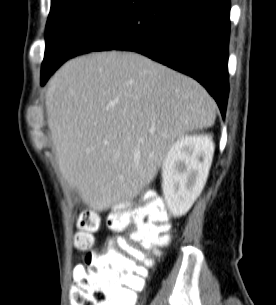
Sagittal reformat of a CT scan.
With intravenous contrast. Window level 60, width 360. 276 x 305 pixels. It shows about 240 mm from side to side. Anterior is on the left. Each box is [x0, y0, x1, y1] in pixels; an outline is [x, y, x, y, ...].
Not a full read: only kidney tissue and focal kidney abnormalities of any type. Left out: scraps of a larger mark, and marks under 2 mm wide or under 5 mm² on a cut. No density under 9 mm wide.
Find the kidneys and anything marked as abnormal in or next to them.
Right kidney [160, 132, 216, 219].
[{"finding": "focal lesion", "kidney": "right", "notes": "smaller than 5 mm in this plane", "location": "[199, 156, 204, 162]"}]